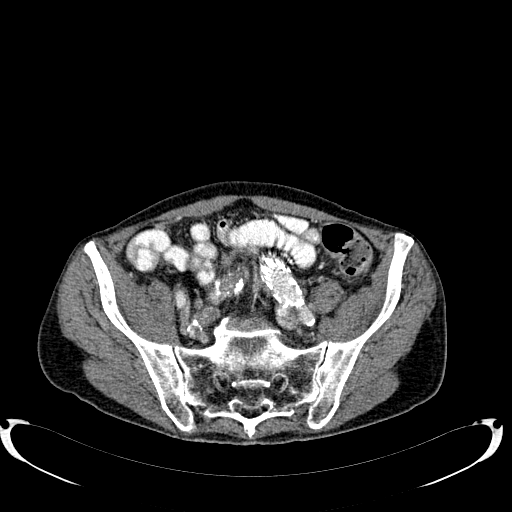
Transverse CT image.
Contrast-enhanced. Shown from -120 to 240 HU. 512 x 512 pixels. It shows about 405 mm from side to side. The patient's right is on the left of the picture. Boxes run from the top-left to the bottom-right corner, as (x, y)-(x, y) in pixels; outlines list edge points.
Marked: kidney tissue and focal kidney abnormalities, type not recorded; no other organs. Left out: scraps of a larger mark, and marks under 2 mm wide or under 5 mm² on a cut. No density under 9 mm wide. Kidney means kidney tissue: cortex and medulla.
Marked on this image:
No kidney is on this slice, which lies roughly 7 cm below the level of the kidney.